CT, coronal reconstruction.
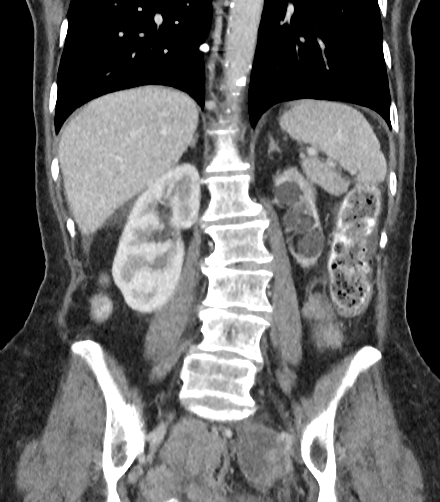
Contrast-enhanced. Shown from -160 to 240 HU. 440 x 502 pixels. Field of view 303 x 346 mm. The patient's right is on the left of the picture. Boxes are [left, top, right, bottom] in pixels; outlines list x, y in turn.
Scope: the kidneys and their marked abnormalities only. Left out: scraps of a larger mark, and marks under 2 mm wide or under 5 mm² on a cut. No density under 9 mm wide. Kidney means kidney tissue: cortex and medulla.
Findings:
Right kidney tissue: outline [186, 164, 192, 165, 196, 169, 200, 179, 198, 217, 195, 222, 187, 228, 181, 229, 174, 227, 171, 223, 171, 204, 167, 200, 164, 201, 157, 206, 156, 212, 159, 217, 154, 233, 150, 238, 152, 243, 156, 247, 164, 248, 174, 241, 181, 244, 184, 254, 178, 281, 161, 307, 152, 311, 135, 310, 130, 306, 123, 292, 112, 276, 112, 266, 118, 251, 121, 235, 135, 205, 152, 183, 158, 177, 169, 170]. Left kidney tissue: in two parts, outline [290, 169, 296, 169, 300, 173, 301, 177, 313, 189, 314, 191, 314, 200, 318, 209, 318, 216, 321, 222, 322, 231, 319, 231, 314, 226, 314, 218, 307, 214, 307, 209, 302, 201, 302, 194, 300, 190, 300, 186, 294, 182, 288, 182, 287, 181, 281, 183, 278, 186, 275, 185, 275, 179, 280, 177, 285, 171] and [292, 251, 317, 266].
No focal abnormality is recorded in either kidney on this cut.